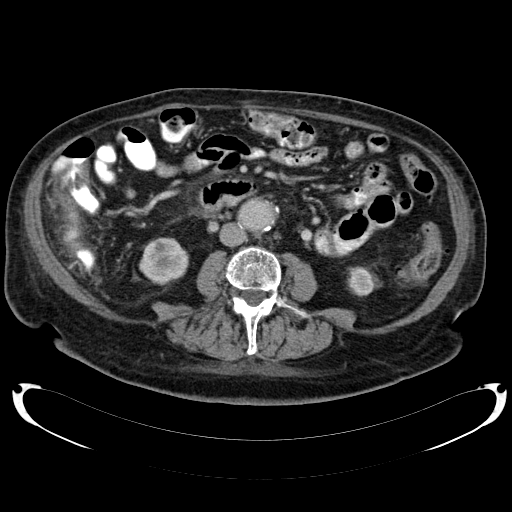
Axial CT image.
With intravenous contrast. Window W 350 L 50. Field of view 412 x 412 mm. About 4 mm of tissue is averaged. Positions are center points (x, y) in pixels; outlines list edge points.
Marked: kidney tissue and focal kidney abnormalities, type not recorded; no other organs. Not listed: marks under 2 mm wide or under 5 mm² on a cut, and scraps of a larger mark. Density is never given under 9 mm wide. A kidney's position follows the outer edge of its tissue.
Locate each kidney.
Right kidney tissue: outline (160, 237) (168, 237) (169, 239) (175, 240) (188, 255) (188, 267) (186, 268) (184, 275) (178, 280) (172, 280) (166, 283) (165, 285) (160, 285) (159, 283) (150, 280) (140, 270) (140, 262) (142, 261) (145, 247) (150, 242) (159, 239); the slice crosses its lower third. Left kidney tissue: outline (357, 267) (365, 268) (366, 270) (368, 270) (372, 273) (375, 277) (378, 278) (378, 286) (367, 296) (355, 295) (350, 290) (348, 285) (348, 278) (350, 274) (350, 271) (353, 268), at the level of its lower third.
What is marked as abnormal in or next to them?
The right kidney has a lesion of 8 mm, anterior part, at center (160, 247).
No lesion is recorded in the left kidney on this cut.